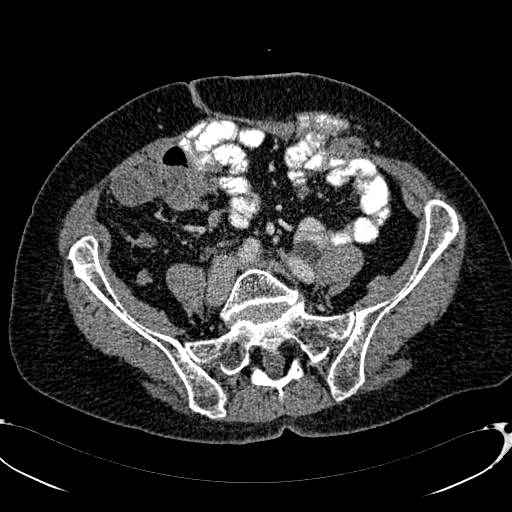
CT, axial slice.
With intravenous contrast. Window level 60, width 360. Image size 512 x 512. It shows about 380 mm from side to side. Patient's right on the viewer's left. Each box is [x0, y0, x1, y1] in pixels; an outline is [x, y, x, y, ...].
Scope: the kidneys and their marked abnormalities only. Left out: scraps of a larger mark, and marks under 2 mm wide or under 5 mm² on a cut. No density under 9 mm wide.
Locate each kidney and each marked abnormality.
No kidney is on this slice, which lies about 3 cm below the level of the kidneys.